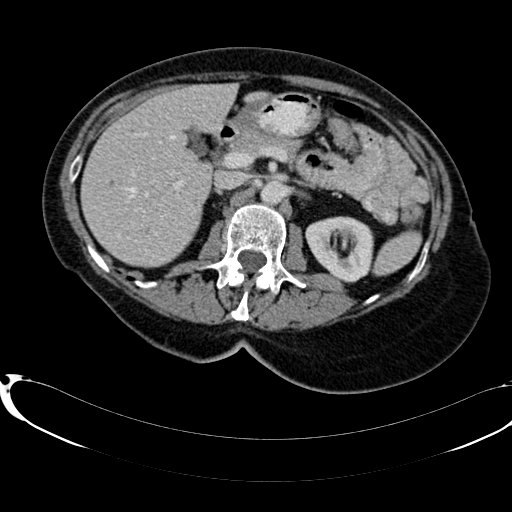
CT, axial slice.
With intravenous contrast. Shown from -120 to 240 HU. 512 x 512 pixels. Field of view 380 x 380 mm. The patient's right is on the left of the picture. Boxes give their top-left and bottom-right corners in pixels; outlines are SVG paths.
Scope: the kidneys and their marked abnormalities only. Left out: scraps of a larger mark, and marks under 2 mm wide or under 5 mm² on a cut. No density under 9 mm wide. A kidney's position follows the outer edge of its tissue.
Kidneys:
The right kidney is not seen on this cut. Left kidney tissue: x1=304 y1=215 x2=375 y2=284; the slice crosses its upper pole.
No lesion is recorded in the left kidney on this cut.